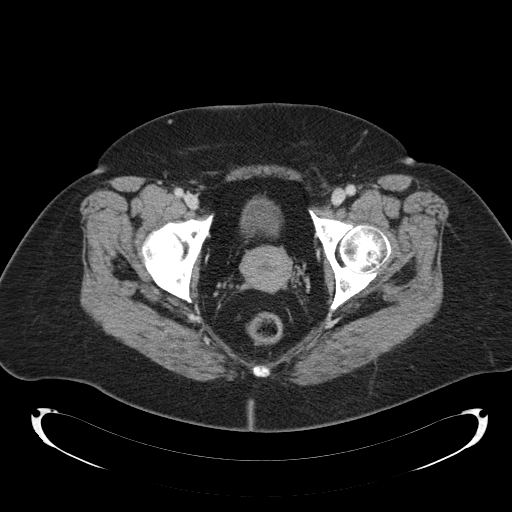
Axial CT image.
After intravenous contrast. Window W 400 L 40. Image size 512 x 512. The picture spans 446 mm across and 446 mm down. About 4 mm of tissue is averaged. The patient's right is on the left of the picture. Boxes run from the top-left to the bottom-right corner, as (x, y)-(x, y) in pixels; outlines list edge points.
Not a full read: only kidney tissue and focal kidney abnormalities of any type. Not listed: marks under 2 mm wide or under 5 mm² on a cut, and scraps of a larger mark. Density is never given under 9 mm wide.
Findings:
This slice is roughly 15 cm below the level of the kidneys and shows no kidney.